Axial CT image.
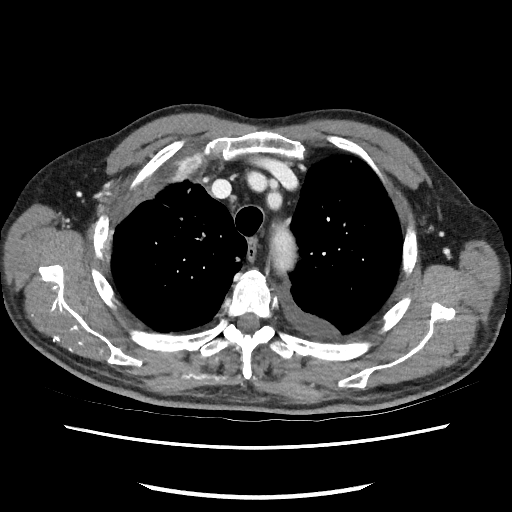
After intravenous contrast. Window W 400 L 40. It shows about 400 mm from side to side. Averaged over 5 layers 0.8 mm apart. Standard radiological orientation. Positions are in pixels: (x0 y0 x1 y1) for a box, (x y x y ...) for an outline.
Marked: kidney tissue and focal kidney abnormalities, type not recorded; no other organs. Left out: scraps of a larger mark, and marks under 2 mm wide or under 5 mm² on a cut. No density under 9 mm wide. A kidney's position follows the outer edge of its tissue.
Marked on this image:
This slice is about 19 cm above the level of the kidneys and shows no kidney.